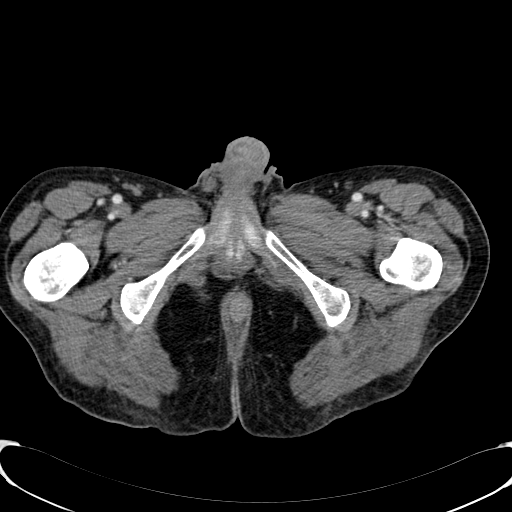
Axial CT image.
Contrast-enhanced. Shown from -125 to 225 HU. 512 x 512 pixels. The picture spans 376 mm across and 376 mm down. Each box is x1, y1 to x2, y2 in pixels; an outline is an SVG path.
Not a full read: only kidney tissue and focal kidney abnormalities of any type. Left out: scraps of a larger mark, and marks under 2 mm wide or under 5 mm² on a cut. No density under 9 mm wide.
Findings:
This slice is roughly 21 cm below the level of the kidneys and shows no kidney.